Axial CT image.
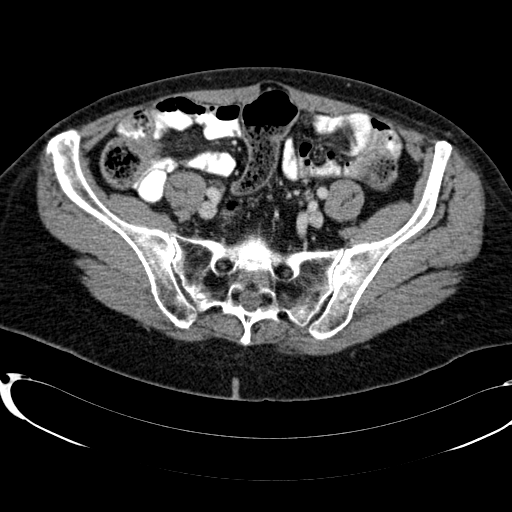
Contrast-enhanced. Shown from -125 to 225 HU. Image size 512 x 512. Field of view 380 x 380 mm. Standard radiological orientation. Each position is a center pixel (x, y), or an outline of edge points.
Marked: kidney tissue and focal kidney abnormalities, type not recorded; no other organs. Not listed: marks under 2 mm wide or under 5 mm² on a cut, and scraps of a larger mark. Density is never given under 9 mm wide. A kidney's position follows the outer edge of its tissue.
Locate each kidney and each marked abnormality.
The slice lies below the level of the kidneys, by roughly 4 cm; no kidney tissue is cut.